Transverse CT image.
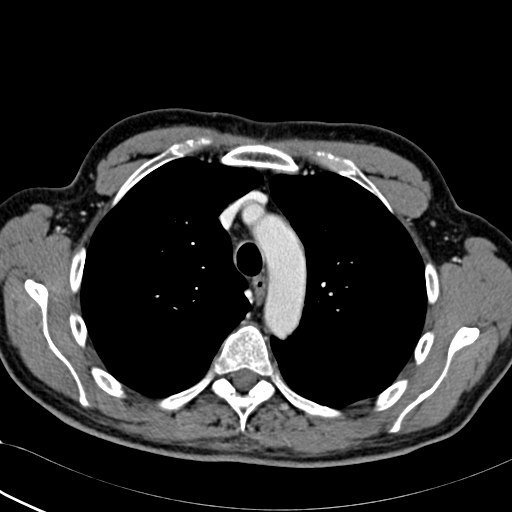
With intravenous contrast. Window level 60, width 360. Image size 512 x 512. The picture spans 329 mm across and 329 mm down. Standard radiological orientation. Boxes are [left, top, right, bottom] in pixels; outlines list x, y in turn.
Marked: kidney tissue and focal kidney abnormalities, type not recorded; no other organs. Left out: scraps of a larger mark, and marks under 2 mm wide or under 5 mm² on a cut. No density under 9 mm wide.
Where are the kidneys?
No kidney is on this slice, which lies roughly 20 cm above the level of the kidney.
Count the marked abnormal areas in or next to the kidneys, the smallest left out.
None.